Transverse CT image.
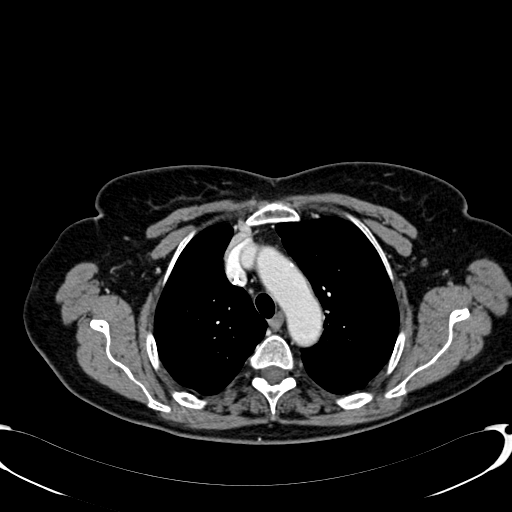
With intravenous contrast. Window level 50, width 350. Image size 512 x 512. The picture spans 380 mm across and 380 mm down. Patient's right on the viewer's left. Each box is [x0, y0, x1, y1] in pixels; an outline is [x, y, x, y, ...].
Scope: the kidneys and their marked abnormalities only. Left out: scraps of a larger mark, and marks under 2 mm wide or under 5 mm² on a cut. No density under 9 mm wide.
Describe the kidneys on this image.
This slice is roughly 19 cm above the level of the kidneys and shows no kidney.